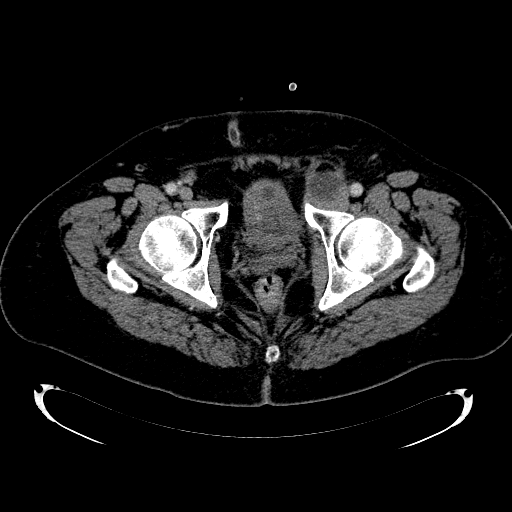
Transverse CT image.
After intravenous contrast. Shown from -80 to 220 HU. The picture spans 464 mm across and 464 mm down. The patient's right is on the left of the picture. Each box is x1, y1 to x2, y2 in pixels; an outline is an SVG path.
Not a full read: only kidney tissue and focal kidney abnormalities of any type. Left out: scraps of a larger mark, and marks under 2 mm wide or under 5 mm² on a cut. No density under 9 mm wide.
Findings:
The slice lies below the level of the kidneys, by about 19 cm; no kidney tissue is cut.